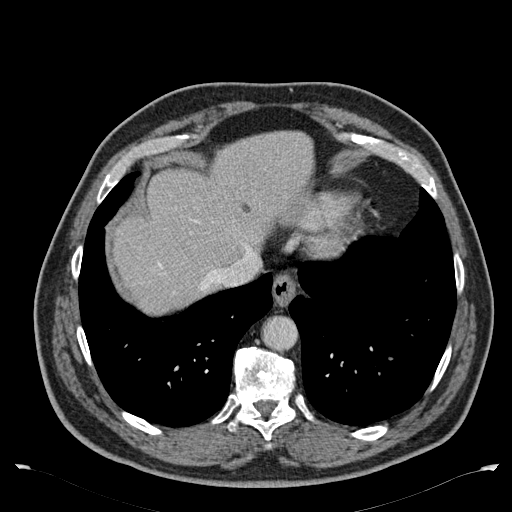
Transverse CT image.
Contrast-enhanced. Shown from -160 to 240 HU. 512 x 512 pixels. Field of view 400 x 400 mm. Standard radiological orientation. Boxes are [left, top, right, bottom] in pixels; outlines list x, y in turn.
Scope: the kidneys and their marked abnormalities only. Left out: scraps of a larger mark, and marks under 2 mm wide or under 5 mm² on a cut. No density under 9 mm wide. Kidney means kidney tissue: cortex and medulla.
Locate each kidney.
The slice lies above the level of the kidneys, by roughly 5 cm; no kidney tissue is cut.
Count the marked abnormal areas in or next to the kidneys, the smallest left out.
None.